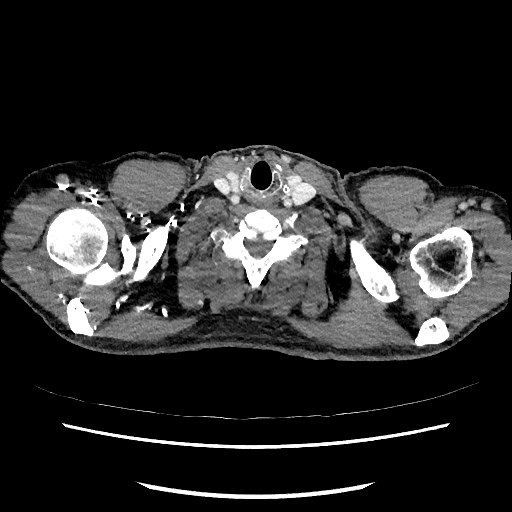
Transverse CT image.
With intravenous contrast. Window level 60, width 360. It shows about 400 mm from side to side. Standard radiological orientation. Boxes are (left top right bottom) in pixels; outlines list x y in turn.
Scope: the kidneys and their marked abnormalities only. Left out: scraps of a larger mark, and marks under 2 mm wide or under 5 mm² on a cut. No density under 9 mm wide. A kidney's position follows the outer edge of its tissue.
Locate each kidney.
This slice is about 27 cm above the level of the kidneys and shows no kidney.
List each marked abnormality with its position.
None.